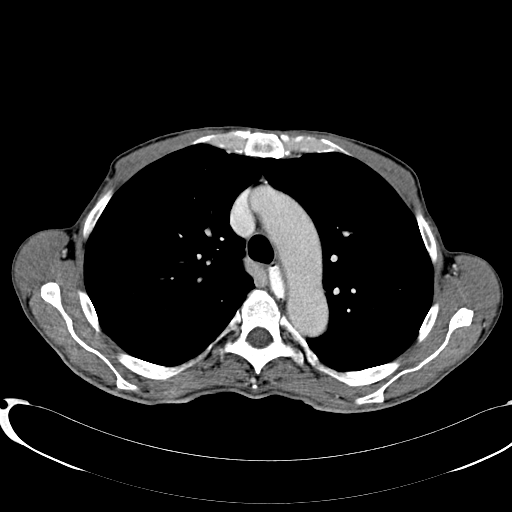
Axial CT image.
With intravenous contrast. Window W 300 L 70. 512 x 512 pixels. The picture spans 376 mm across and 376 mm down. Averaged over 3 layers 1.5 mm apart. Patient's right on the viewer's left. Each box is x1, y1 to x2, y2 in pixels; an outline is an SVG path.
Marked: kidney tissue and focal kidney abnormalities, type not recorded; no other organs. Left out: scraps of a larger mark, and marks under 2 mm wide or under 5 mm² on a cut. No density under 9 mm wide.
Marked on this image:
The slice lies above the level of the kidneys, by about 18 cm; no kidney tissue is cut.